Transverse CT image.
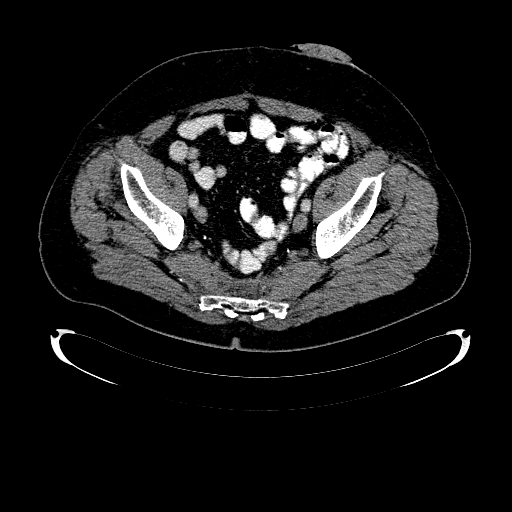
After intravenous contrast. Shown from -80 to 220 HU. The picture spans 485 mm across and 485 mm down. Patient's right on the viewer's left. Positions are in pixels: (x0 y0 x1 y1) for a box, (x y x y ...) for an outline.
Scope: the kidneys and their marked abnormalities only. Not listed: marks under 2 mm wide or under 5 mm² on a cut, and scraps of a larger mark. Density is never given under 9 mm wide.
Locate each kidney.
No kidney is on this slice, which lies roughly 11 cm below the level of the kidneys.
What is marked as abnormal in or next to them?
None.